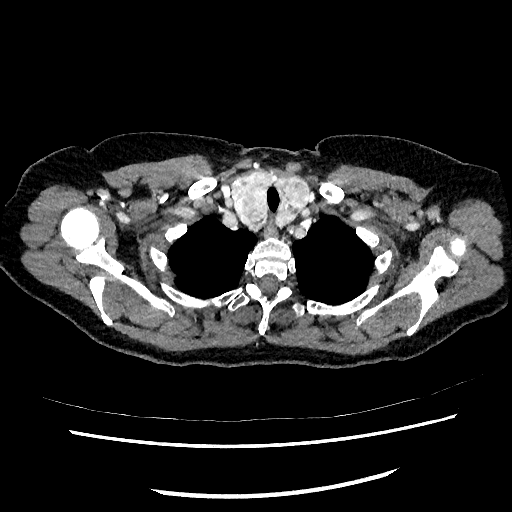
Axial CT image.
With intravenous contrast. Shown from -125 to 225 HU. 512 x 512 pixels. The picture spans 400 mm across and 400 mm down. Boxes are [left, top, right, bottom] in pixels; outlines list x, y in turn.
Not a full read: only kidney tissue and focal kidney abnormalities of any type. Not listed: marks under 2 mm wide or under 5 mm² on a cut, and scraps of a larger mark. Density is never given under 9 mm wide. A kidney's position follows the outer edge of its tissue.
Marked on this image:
The slice lies above the level of the kidneys, by about 22 cm; no kidney tissue is cut.